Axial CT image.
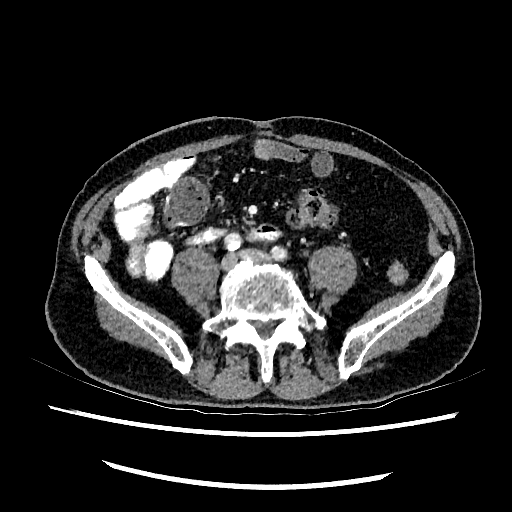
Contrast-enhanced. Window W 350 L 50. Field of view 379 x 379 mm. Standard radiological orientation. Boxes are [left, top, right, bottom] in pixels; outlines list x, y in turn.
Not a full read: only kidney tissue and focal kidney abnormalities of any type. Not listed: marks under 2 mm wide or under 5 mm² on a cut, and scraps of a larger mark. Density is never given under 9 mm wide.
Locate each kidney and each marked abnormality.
No kidney is on this slice, which lies about 6 cm below the level of the kidneys.